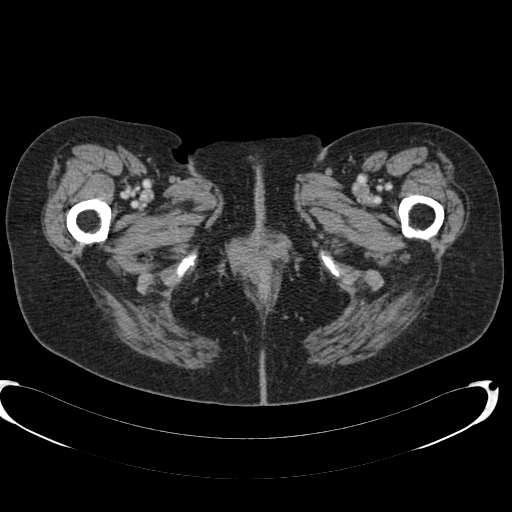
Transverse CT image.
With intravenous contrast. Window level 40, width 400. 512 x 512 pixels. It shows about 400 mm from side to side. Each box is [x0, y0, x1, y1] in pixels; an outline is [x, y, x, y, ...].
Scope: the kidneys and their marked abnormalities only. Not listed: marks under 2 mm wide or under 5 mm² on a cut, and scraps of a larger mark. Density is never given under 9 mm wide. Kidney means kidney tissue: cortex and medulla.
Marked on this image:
No kidney is on this slice, which lies roughly 21 cm below the level of the kidneys.